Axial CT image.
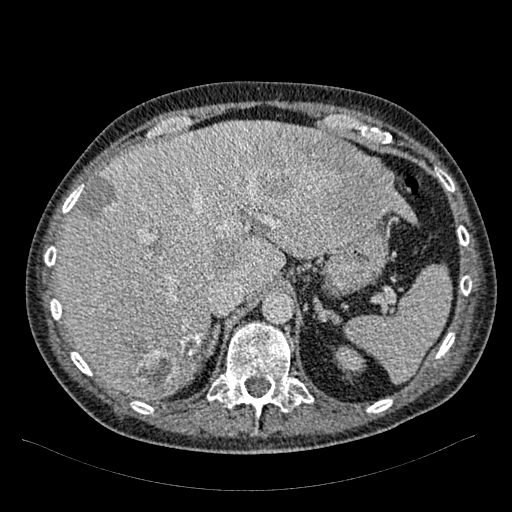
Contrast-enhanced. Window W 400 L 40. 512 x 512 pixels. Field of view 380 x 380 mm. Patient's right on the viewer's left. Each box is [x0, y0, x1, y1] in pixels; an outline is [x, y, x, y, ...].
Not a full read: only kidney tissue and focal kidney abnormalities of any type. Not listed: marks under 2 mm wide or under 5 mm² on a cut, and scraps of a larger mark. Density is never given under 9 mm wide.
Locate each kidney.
No right kidney on this image. Left kidney tissue: outline [341, 347, 353, 349, 360, 356, 364, 363, 364, 366, 360, 372, 350, 371, 343, 366, 341, 366, 338, 363, 337, 352, 338, 349]; the slice crosses its upper pole.
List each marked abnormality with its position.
The left kidney shows no marked focal lesion here.